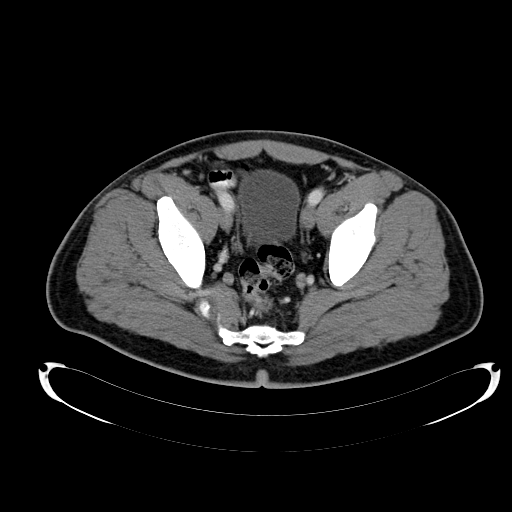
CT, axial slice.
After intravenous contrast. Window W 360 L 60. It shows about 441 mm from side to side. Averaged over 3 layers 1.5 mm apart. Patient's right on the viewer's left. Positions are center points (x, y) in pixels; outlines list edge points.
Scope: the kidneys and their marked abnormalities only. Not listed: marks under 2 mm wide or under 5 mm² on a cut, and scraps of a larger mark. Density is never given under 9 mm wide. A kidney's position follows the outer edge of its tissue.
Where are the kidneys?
This slice is about 13 cm below the level of the kidneys and shows no kidney.
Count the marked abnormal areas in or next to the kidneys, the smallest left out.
None.